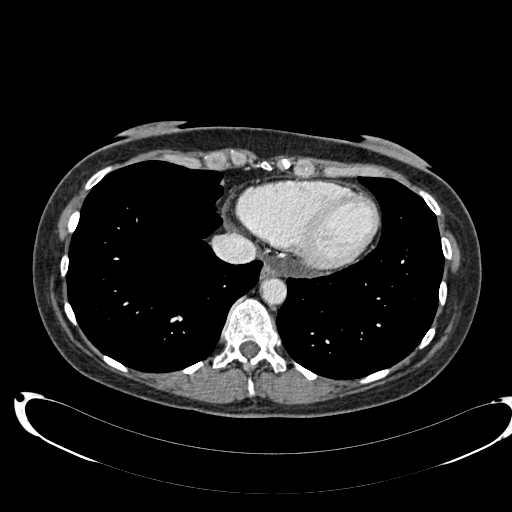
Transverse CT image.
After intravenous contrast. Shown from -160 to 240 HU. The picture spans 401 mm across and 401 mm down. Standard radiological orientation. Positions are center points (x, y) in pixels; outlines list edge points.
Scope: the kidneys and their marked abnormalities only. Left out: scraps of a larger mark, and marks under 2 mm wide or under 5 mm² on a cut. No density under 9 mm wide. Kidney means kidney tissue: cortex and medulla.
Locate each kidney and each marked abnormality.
This slice is about 6 cm above the level of the kidneys and shows no kidney.